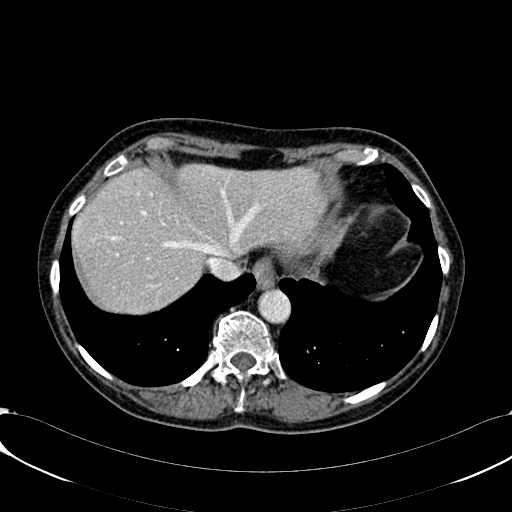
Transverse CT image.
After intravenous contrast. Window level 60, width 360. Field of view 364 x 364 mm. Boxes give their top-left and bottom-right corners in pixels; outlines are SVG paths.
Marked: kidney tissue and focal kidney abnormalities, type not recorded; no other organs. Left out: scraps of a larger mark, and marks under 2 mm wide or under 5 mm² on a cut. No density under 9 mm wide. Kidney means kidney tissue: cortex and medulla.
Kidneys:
The slice lies above the level of the kidneys, by roughly 6 cm; no kidney tissue is cut.